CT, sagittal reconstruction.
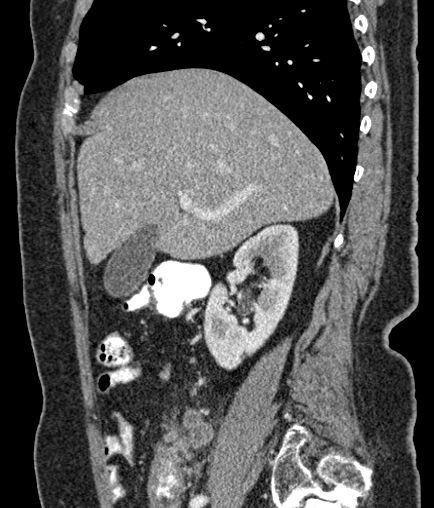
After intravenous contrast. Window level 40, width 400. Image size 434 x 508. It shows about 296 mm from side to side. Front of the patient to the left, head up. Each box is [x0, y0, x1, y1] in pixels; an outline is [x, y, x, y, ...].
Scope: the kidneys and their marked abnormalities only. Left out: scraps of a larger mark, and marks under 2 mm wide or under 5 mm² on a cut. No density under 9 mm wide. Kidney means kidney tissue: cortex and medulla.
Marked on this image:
The right renal parenchyma is at [202, 223, 301, 371].
No focal abnormality is marked in the right kidney on this image.